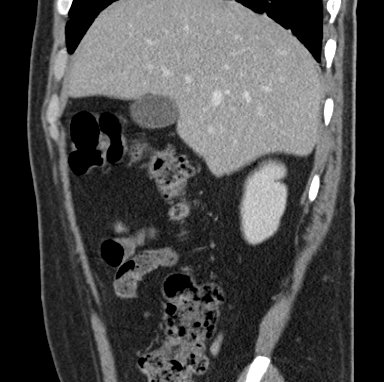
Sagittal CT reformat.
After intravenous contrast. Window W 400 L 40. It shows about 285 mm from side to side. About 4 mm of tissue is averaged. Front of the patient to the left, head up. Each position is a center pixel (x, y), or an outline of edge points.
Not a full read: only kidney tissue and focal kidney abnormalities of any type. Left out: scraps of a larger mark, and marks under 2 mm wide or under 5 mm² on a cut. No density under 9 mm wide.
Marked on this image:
Right kidney tissue: outline (269, 161) (275, 162) (285, 171) (277, 180) (286, 187) (287, 199) (274, 232) (262, 241) (252, 243) (247, 240) (243, 231) (243, 218) (241, 214) (241, 208) (244, 200) (246, 186) (249, 179) (260, 166).
No focal abnormality is marked in the right kidney on this image.